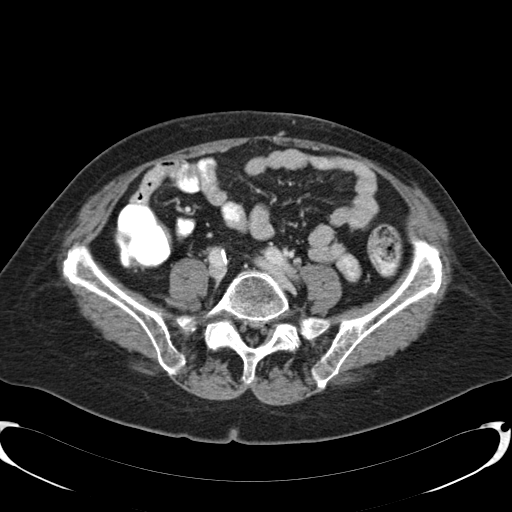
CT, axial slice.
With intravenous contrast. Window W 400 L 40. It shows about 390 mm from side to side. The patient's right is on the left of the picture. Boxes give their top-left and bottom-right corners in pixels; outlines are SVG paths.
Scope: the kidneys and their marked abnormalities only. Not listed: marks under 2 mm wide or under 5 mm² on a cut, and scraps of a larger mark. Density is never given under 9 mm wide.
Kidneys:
No kidney is on this slice, which lies about 4 cm below the level of the kidney.